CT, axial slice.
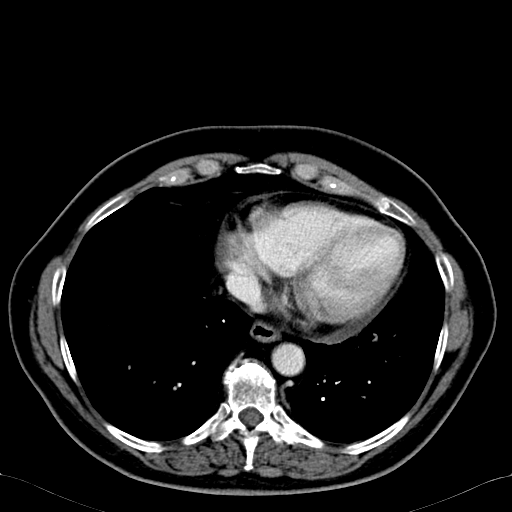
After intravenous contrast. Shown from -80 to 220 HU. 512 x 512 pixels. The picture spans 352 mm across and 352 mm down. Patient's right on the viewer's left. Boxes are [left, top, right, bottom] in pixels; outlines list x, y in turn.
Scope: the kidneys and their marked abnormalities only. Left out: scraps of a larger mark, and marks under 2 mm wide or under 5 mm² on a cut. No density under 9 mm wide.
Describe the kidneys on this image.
The slice lies above the level of the kidney, by roughly 8 cm; no kidney tissue is cut.